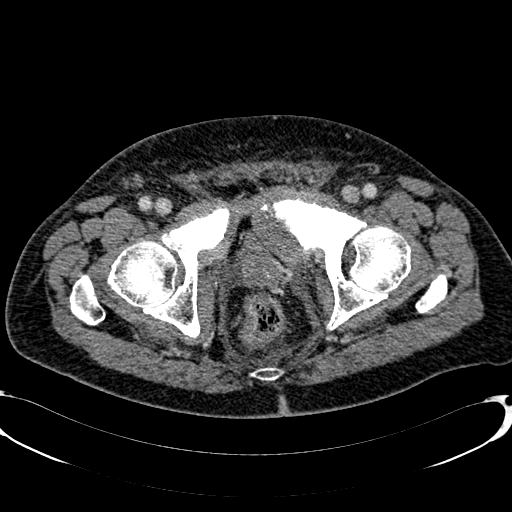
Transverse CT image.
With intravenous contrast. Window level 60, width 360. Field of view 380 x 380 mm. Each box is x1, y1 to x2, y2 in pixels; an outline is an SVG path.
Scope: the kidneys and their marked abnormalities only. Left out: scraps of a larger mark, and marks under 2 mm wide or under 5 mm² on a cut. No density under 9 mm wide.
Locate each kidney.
The slice lies below the level of the kidneys, by about 18 cm; no kidney tissue is cut.
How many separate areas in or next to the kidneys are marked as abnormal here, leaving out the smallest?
None.